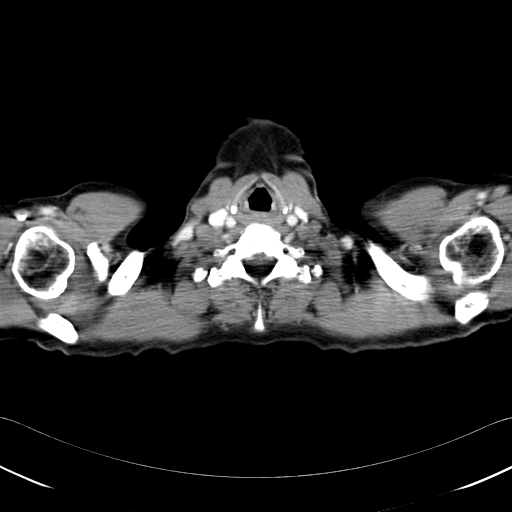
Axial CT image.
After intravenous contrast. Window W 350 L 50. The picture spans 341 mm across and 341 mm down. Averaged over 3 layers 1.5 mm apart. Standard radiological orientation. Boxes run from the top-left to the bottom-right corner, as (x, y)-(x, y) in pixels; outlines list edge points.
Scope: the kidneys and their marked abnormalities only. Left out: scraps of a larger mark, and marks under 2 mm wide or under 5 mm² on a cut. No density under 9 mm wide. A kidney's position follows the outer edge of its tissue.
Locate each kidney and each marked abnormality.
This slice is about 24 cm above the level of the kidneys and shows no kidney.